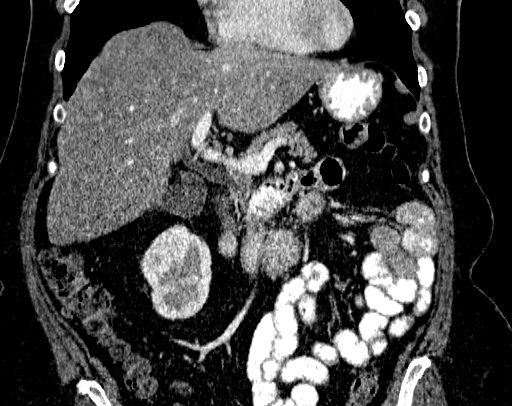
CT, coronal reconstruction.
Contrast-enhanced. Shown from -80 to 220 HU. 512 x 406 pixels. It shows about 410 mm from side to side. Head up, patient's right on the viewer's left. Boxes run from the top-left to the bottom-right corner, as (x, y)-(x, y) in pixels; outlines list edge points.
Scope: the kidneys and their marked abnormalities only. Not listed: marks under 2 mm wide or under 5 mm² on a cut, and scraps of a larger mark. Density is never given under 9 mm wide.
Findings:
Right kidney (141, 225)-(213, 322). The left kidney is not seen on this cut.
No focal abnormality is marked in the right kidney on this image.